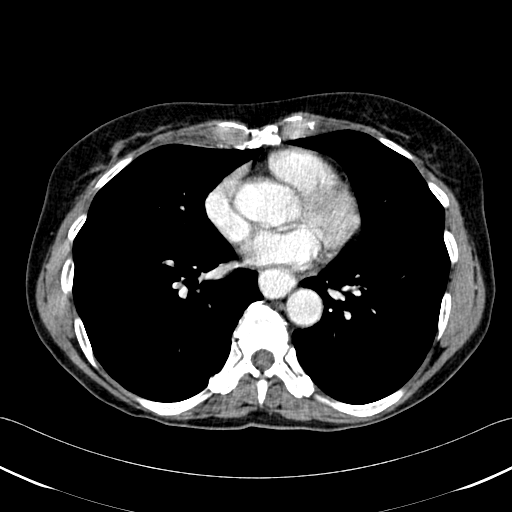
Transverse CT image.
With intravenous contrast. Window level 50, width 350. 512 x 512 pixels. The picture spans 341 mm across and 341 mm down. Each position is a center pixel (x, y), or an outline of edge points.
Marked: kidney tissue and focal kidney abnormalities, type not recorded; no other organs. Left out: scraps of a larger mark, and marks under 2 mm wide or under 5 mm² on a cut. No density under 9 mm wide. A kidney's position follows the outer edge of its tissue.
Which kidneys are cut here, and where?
No kidney is on this slice, which lies roughly 7 cm above the level of the kidneys.
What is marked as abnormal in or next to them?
None.